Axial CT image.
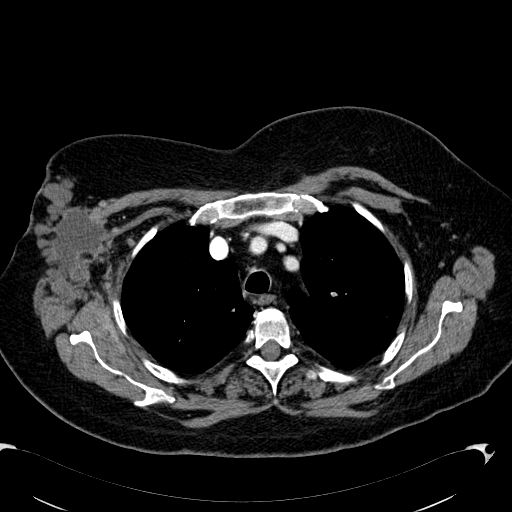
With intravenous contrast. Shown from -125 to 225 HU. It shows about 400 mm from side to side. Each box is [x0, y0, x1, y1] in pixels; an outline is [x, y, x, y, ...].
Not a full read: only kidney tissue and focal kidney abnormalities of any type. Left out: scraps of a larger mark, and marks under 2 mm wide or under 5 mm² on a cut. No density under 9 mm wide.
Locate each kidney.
No kidney is on this slice, which lies roughly 20 cm above the level of the kidneys.
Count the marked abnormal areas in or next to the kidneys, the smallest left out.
None.